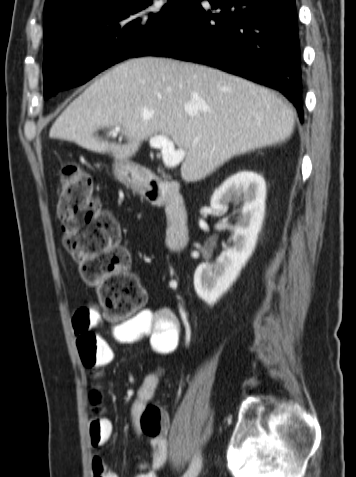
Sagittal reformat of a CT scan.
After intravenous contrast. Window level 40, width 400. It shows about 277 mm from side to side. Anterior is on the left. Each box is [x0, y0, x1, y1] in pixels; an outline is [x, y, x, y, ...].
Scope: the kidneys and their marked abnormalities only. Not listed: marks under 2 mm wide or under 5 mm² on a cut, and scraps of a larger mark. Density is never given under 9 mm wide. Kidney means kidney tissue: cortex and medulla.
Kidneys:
The right renal parenchyma is at [191, 168, 269, 307].
No lesion is recorded in the right kidney on this cut.